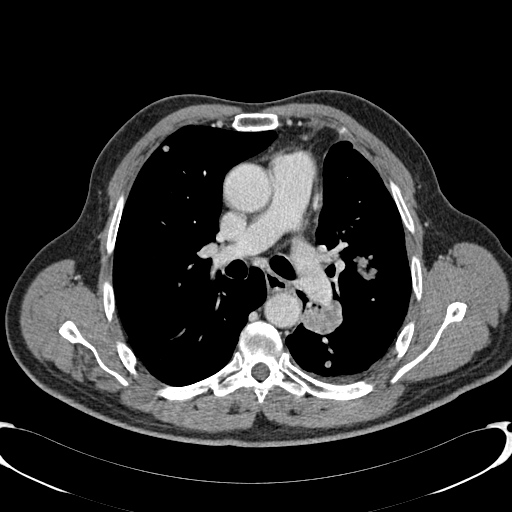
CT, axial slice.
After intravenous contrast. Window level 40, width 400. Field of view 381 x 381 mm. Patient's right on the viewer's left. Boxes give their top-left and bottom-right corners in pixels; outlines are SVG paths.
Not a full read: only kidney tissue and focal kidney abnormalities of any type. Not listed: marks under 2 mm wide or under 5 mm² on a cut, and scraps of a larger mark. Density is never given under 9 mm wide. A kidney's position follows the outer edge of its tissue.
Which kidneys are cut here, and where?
The slice lies above the level of the kidneys, by roughly 17 cm; no kidney tissue is cut.
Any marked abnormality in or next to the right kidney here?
No.
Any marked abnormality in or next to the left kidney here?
No.